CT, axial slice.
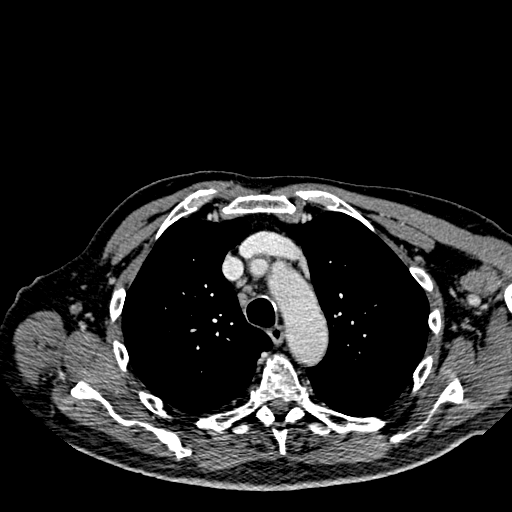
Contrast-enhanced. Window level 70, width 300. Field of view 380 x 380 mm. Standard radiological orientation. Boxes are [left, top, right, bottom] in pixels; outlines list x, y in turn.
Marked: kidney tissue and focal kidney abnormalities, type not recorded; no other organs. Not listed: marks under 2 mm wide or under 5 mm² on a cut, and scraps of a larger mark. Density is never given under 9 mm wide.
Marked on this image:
This slice is about 21 cm above the level of the kidney and shows no kidney.